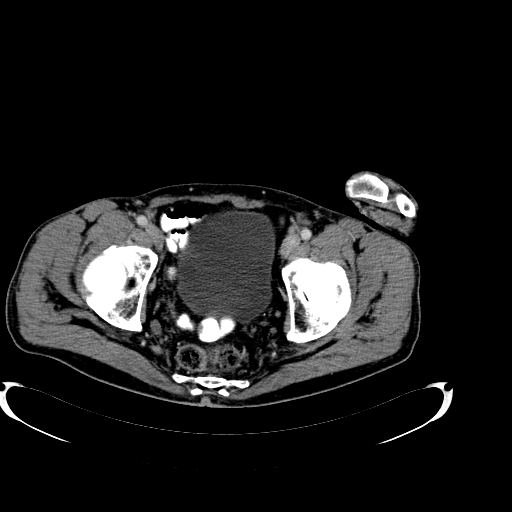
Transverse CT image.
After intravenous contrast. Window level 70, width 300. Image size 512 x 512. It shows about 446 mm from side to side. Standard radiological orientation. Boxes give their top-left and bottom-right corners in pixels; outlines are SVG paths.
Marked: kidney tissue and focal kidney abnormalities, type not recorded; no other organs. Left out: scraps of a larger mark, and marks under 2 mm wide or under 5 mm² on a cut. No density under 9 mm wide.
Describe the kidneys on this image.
This slice is about 14 cm below the level of the kidneys and shows no kidney.